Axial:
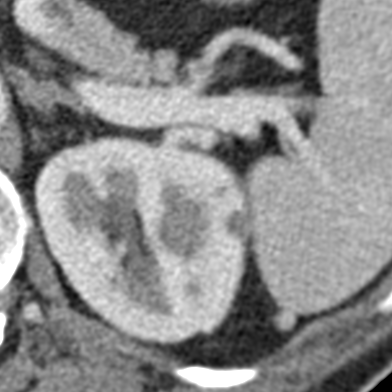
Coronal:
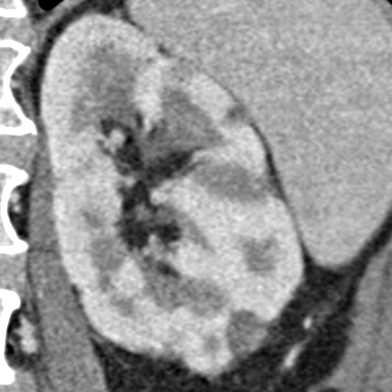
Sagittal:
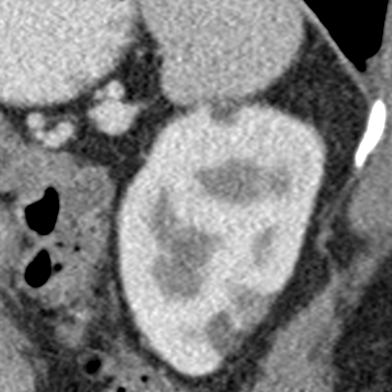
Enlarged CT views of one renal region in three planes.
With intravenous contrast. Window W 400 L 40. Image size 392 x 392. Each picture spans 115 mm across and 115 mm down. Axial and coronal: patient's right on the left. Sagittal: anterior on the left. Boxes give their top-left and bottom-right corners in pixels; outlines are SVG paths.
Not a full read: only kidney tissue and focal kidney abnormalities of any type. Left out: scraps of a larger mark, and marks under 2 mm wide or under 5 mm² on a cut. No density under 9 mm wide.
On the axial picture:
Left kidney tissue: outline M107 138H125L128 141L149 145L171 144L192 147L195 152L213 158L235 177L244 207L241 211L231 215L227 219L226 224L231 233L244 235L245 253L241 259L240 274L235 294L230 298L226 316L214 329L197 332L195 336L189 339H182L174 343L153 342L148 339L130 337L127 332L111 326L98 311L90 308L84 302L83 297L69 283L63 266L56 260L53 248L46 239L43 222L38 211L35 183L42 174L44 167L55 156L65 153L69 148L105 141Z.
Lesion of the left kidney, lateral part, 0.7 x 0.6 cm, at x1=224 y1=210 x2=247 y2=237.
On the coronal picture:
Left kidney tissue: outline M90 11L116 16L147 35L157 49L175 61V73L179 78H187L197 69H201L226 91L227 101L230 105L227 111V120L236 125H248L254 129L260 139L266 157L268 181L273 194L286 206L289 218L293 222L294 230L301 242L304 275L288 304L279 318L271 325L265 337L259 342H255L254 338L260 326L259 320L249 312L235 313L230 319L225 338L238 356L222 369L197 370L175 357L147 354L110 343L89 320L76 284L66 270L56 230V183L50 149L45 139L43 81L45 67L50 60L57 40L70 23Z.
0.6 x 0.4 cm lesion of the left kidney, lateral upper pole, at x1=173 y1=62 x2=197 y2=81.
1.2 x 0.9 cm lesion of the left kidney, lateral lower pole, at x1=223 y1=309 x2=262 y2=354.
The left kidney has a lesion of 0.7 x 0.5 cm, lateral part, at x1=224 y1=104 x2=248 y2=128.
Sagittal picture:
Left kidney tissue: outline M251 105L269 107L304 123L318 132L325 147V166L321 183L312 206L304 244L298 255L295 270L282 293L275 297L266 295H243L237 297L234 300V311L241 316L256 317L248 337L244 339L237 333L226 314L221 313L215 316L207 329L208 337L216 349L229 353L221 365L208 375H185L167 364L147 343L142 330L135 321L125 295L120 269L118 216L125 193L141 171L153 145L163 131L176 119L184 114L200 113L211 107L213 120L217 124L222 125L231 122L238 109Z.
Lesion of the left kidney, posterior lower pole, 1.1 x 1.0 cm, at x1=205 y1=311 x2=244 y2=353.
Lesion of the left kidney, 0.8 x 0.6 cm, at x1=209 y1=104 x2=238 y2=127.
1.2 x 0.8 cm lesion of the left kidney, posterior lower pole, at x1=230 y1=292 x2=274 y2=319.
The lesion at x1=224 y1=210 x2=247 y2=237 (axial), x1=224 y1=104 x2=248 y2=128 (coronal) and x1=209 y1=104 x2=238 y2=127 (sagittal) is one and the same: left kidney, lateral part, at the junction of the mid portion and upper pole, 6 x 7 x 6 mm (transverse x AP x craniocaudal).